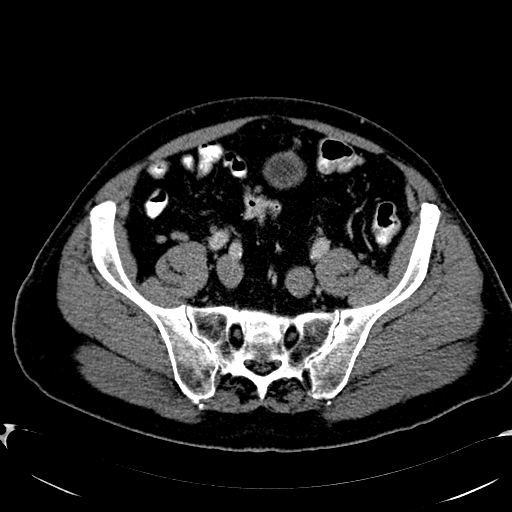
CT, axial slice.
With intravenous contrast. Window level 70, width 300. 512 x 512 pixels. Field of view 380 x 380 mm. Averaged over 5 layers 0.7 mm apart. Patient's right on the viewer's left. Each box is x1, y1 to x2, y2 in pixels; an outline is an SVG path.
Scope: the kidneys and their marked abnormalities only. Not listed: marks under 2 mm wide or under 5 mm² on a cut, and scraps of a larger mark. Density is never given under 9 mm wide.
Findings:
No kidney is on this slice, which lies roughly 9 cm below the level of the kidney.